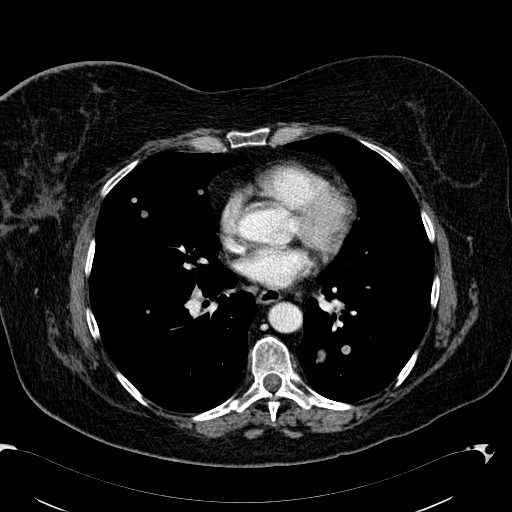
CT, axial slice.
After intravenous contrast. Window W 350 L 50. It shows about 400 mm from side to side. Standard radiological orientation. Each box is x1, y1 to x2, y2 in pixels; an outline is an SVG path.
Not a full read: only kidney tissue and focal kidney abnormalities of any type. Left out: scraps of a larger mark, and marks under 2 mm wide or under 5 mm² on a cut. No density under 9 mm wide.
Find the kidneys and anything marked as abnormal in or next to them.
This slice is roughly 9 cm above the level of the kidneys and shows no kidney.